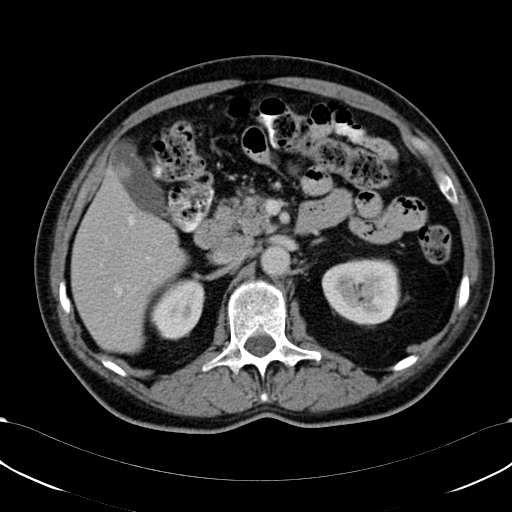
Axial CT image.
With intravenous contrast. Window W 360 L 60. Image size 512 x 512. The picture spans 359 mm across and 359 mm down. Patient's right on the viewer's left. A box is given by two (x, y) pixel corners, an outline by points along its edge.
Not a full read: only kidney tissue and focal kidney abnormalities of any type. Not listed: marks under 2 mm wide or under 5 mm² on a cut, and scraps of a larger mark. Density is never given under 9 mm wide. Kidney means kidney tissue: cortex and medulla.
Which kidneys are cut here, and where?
Right kidney (151, 279)-(206, 340), cut through its upper third. Left kidney (320, 258)-(401, 327); the slice crosses its upper third.
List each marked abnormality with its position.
No lesion is recorded in either kidney on this cut.